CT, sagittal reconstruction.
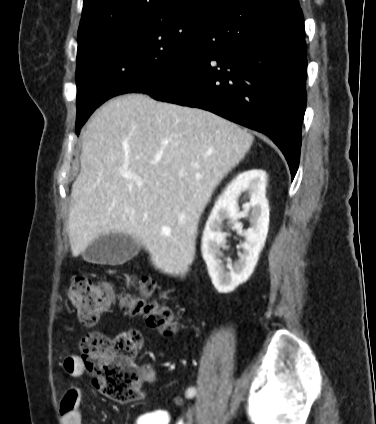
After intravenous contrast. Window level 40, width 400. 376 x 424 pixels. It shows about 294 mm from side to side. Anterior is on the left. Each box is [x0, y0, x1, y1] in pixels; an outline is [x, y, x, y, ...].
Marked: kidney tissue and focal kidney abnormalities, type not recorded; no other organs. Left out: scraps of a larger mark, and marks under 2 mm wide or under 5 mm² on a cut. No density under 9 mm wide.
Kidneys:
Right kidney tissue: [200, 167, 272, 296].